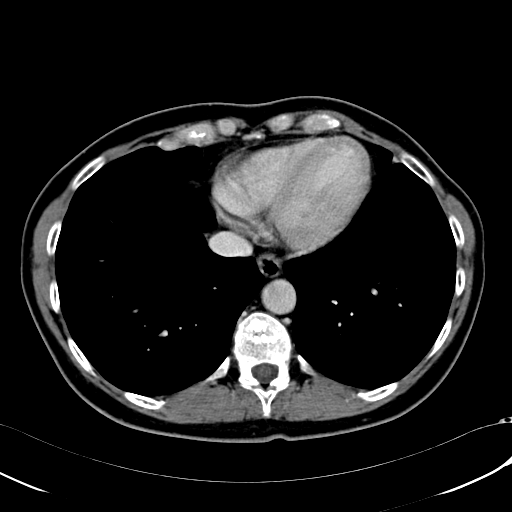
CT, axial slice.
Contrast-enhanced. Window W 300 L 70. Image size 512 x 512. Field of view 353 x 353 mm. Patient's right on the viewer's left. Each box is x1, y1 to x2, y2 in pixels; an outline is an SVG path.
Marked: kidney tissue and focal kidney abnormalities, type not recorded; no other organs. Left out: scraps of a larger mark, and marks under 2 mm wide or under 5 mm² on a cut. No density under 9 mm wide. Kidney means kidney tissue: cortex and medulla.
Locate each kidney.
The slice lies above the level of the kidneys, by about 6 cm; no kidney tissue is cut.
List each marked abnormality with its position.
None.